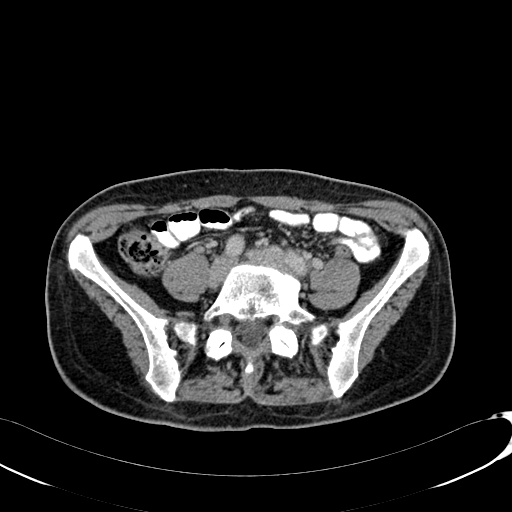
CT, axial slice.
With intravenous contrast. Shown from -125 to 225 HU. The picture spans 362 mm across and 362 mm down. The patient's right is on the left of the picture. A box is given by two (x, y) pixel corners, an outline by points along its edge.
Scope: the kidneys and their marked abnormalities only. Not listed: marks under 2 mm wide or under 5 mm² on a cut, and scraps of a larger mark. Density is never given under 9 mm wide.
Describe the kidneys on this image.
This slice is roughly 6 cm below the level of the kidneys and shows no kidney.